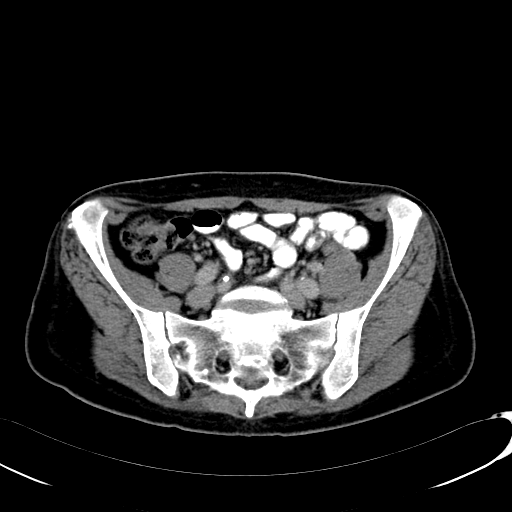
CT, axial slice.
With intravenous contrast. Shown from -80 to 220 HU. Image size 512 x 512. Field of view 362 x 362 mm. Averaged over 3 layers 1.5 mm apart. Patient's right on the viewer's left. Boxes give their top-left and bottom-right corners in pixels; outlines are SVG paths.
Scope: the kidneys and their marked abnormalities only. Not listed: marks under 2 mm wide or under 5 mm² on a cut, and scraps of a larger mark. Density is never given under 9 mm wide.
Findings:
No kidney is on this slice, which lies roughly 9 cm below the level of the kidneys.